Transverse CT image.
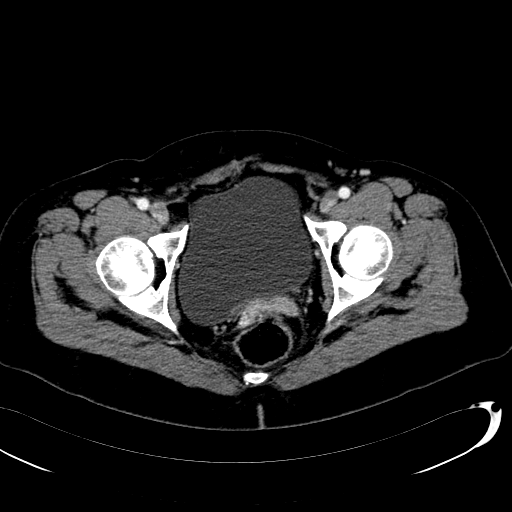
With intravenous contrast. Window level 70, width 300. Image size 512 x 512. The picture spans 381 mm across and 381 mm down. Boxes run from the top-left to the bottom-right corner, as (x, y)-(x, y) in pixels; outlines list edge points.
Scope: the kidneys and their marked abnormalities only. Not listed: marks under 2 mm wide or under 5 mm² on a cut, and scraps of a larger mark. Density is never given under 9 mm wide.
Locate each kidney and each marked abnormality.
No kidney is on this slice, which lies about 14 cm below the level of the kidneys.